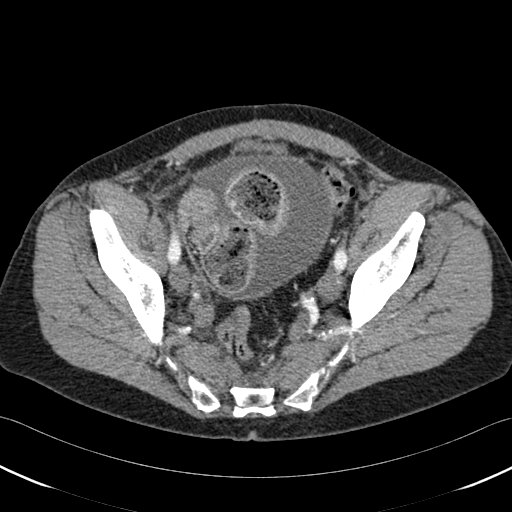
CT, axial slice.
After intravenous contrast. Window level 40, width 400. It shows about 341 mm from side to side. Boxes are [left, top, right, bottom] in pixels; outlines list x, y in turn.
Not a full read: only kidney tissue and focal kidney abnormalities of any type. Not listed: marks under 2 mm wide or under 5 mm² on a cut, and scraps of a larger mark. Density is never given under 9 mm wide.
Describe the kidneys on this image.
This slice is about 13 cm below the level of the kidneys and shows no kidney.